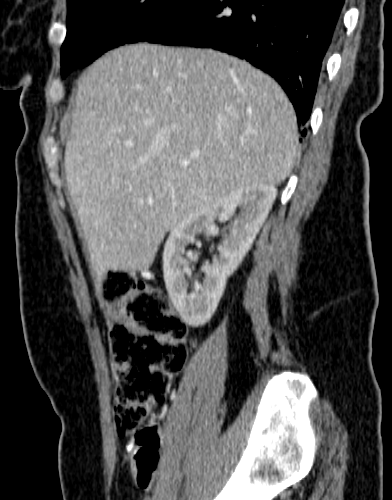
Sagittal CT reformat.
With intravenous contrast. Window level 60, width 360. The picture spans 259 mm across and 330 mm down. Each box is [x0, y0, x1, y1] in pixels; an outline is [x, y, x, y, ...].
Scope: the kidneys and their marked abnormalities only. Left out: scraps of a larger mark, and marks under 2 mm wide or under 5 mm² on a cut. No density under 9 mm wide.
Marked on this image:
Right kidney tissue: outline [251, 184, 271, 184, 274, 186, 278, 192, 273, 203, 273, 206, 269, 211, 266, 220, 256, 237, 253, 247, 241, 262, 237, 270, 229, 278, 229, 282, 218, 307, 210, 320, 200, 327, 191, 327, 189, 325, 186, 325, 180, 320, 177, 312, 173, 307, 163, 277, 163, 252, 164, 246, 168, 240, 169, 235, 185, 220, 190, 218, 198, 211, 202, 211, 209, 207, 218, 198, 221, 198, 229, 193, 232, 193, 235, 189, 240, 189, 244, 186, 249, 186].
No lesion is recorded in the right kidney on this cut.